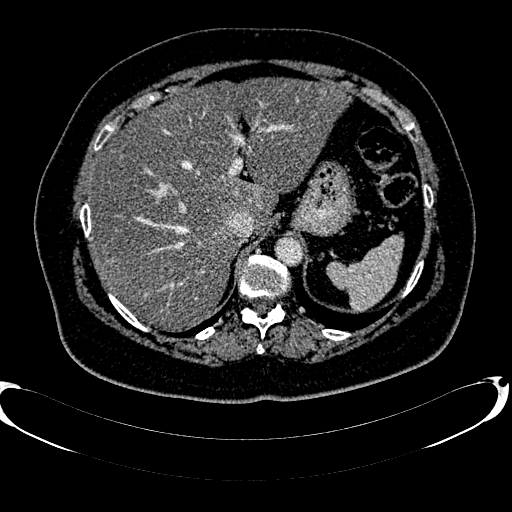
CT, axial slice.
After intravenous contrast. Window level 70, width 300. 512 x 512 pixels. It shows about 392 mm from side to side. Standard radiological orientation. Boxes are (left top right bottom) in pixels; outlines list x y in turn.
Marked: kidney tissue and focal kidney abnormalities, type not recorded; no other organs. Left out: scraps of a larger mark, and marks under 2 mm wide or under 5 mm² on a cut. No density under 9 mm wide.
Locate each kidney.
No kidney is on this slice, which lies less than 3 cm above the level of the kidneys.
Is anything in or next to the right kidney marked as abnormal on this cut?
No.
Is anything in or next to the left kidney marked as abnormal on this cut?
No.